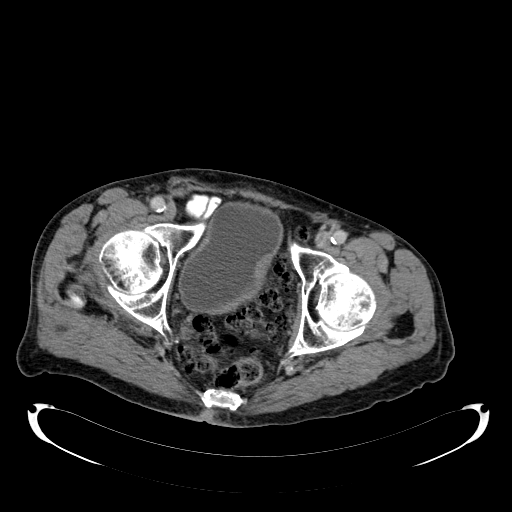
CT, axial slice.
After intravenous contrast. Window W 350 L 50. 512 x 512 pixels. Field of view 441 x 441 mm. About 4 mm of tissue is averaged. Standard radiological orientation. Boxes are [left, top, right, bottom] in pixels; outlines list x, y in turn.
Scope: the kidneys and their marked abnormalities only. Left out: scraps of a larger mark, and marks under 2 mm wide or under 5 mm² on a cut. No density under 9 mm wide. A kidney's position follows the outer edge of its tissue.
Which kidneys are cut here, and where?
The slice lies below the level of the kidneys, by roughly 12 cm; no kidney tissue is cut.
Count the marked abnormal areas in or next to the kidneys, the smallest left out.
None.